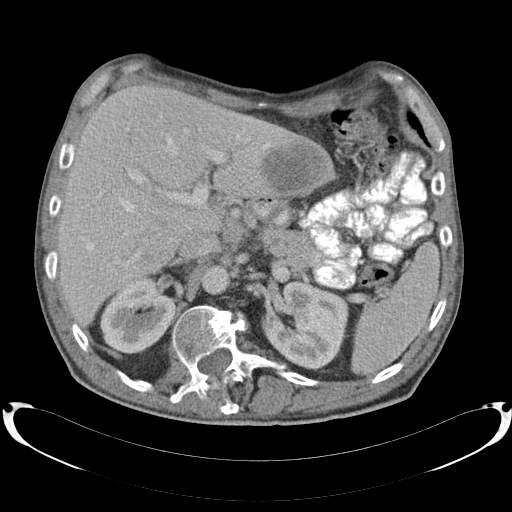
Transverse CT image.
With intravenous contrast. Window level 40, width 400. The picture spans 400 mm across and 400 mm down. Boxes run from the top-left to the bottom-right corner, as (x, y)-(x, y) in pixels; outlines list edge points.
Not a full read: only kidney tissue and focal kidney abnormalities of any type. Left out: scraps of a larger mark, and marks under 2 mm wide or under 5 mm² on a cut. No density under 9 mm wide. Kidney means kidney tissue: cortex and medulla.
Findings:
Right kidney tissue: outline (140, 280) (152, 280) (157, 285) (158, 288) (160, 288) (163, 285) (164, 295) (172, 298) (174, 301) (175, 314) (165, 333) (150, 347) (144, 349) (143, 351) (125, 353) (118, 351) (117, 349) (114, 349) (106, 343) (104, 334) (102, 333) (101, 329) (102, 315) (104, 314) (106, 307) (113, 300) (113, 298) (118, 295) (118, 293) (121, 292) (124, 288) (126, 288) (128, 285) (139, 282), at the level of its upper pole. Left kidney tissue: outline (293, 282) (305, 283) (311, 285) (312, 287) (321, 289) (322, 291) (334, 293) (336, 296) (342, 298) (347, 305) (346, 326) (344, 327) (342, 343) (340, 344) (337, 356) (328, 365) (321, 367) (320, 369) (306, 369) (305, 367) (293, 364) (292, 362) (287, 360) (281, 353) (276, 351) (273, 345) (266, 338) (264, 329) (262, 328) (265, 312) (272, 312) (278, 316) (286, 326) (294, 330) (295, 332) (297, 331) (296, 324) (294, 323) (294, 318) (289, 314) (291, 312) (289, 311) (287, 303) (284, 300) (283, 293) (285, 285), at the level of its mid portion.
No focal abnormality is marked in either kidney on this image.